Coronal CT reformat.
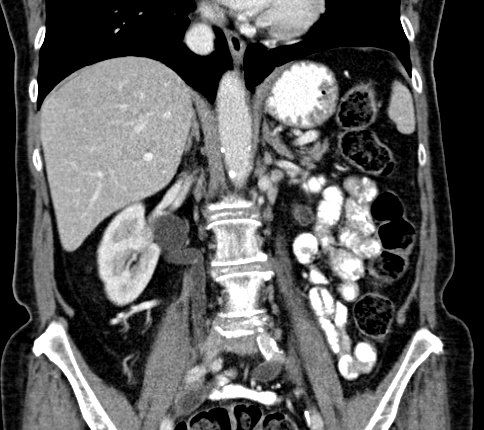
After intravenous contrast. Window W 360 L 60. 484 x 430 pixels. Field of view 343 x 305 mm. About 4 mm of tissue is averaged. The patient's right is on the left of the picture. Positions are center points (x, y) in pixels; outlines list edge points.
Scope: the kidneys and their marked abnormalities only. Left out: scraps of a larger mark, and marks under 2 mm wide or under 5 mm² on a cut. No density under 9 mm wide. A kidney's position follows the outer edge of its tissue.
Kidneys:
Right kidney tissue: outline (137, 202) (142, 203) (144, 206) (144, 220) (146, 229) (145, 234) (149, 240) (158, 245) (160, 254) (150, 282) (143, 292) (132, 303) (121, 306) (114, 303) (110, 299) (106, 291) (106, 287) (99, 271) (99, 247) (106, 229) (116, 215) (127, 206). No left kidney on this image.
No focal lesion is recorded in the right kidney on this cut.